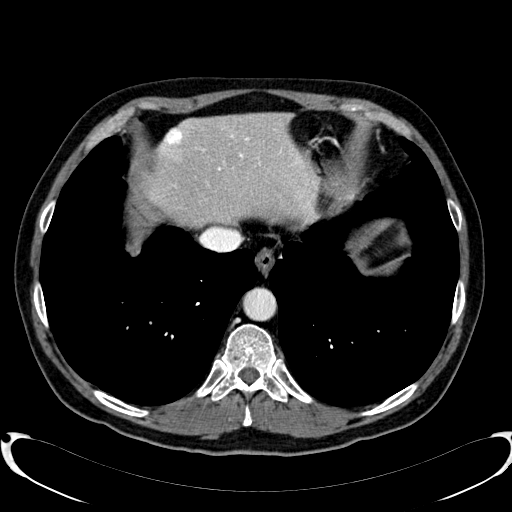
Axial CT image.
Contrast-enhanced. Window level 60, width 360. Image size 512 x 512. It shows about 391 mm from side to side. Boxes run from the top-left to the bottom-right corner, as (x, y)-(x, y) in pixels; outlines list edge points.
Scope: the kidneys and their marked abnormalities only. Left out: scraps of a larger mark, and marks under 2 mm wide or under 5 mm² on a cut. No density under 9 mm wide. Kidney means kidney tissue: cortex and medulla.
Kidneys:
This slice is roughly 7 cm above the level of the kidney and shows no kidney.